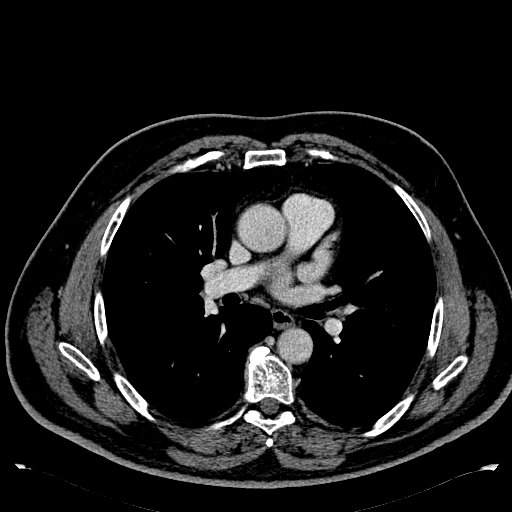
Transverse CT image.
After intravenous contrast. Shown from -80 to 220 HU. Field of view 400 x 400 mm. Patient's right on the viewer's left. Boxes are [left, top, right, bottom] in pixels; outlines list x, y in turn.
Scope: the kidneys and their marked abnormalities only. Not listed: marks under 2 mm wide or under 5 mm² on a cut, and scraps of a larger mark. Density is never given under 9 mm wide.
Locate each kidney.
This slice is roughly 14 cm above the level of the kidneys and shows no kidney.
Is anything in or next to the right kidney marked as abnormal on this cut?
No.
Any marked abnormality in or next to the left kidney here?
No.